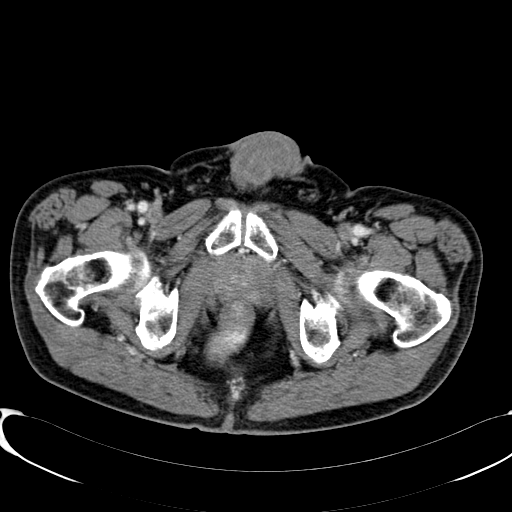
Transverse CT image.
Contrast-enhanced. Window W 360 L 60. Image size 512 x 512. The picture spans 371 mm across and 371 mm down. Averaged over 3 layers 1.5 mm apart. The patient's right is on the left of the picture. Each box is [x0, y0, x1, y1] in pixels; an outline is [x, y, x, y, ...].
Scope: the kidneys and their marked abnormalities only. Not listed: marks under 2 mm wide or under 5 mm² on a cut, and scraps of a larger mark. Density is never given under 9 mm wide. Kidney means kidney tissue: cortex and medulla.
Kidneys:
No kidney is on this slice, which lies about 21 cm below the level of the kidneys.